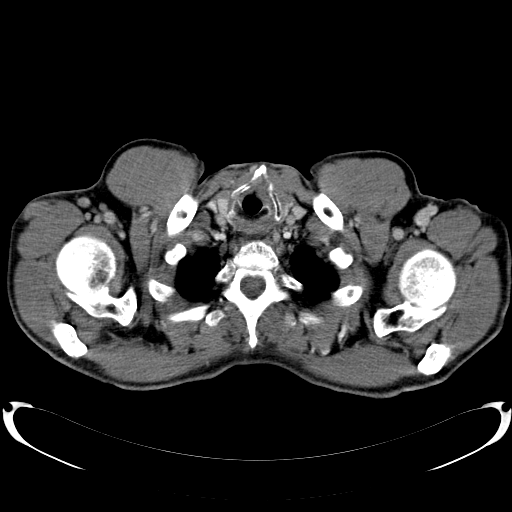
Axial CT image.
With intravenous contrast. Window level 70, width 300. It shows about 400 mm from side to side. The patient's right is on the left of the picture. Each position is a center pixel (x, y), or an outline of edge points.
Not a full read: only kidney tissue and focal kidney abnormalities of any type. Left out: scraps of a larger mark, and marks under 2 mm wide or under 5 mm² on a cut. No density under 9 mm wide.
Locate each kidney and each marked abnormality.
The slice lies above the level of the kidneys, by about 21 cm; no kidney tissue is cut.